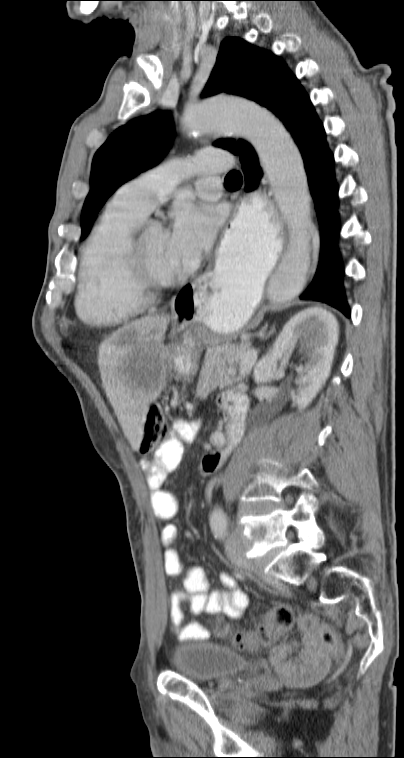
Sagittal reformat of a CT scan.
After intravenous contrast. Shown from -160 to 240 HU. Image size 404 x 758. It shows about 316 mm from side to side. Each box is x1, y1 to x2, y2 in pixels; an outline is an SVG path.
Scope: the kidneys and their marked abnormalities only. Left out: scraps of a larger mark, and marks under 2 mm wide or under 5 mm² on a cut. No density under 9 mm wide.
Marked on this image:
Left kidney tissue: outline M310 307H321L332 313L335 316L338 323L339 332L331 372L328 379L308 407L299 409L293 404V396L298 388V375L296 367L301 365L299 360V351L297 348L296 349L295 362L280 363L276 368L277 378L271 384L257 383L254 380L253 374L255 366L271 348L272 344L287 322L303 309H308Z.
The left kidney shows no marked lesion here.